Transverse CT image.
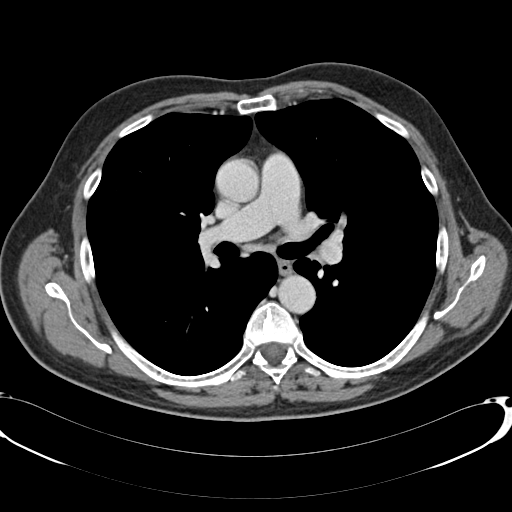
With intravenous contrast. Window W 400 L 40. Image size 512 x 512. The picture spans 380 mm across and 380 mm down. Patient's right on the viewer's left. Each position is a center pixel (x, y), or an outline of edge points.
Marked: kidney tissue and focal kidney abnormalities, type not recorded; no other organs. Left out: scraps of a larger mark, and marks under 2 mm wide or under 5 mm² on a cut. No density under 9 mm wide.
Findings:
No kidney is on this slice, which lies about 13 cm above the level of the kidneys.